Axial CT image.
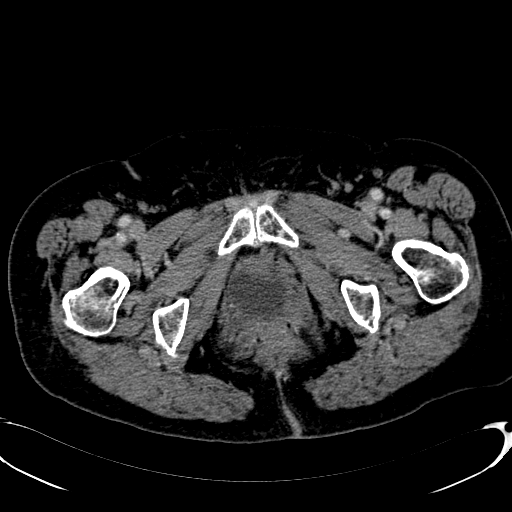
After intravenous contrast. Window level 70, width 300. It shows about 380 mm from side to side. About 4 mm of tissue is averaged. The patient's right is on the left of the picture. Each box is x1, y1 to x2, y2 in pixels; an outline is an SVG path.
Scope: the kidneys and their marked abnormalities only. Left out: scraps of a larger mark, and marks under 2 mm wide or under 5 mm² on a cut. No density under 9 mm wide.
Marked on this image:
The slice lies below the level of the kidneys, by roughly 16 cm; no kidney tissue is cut.